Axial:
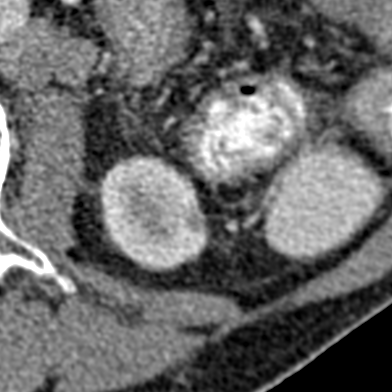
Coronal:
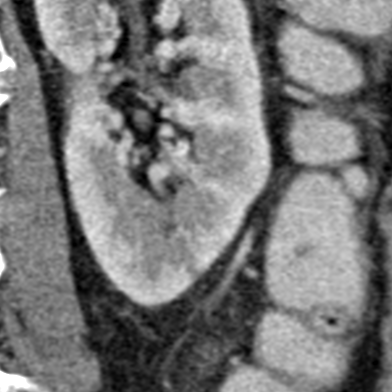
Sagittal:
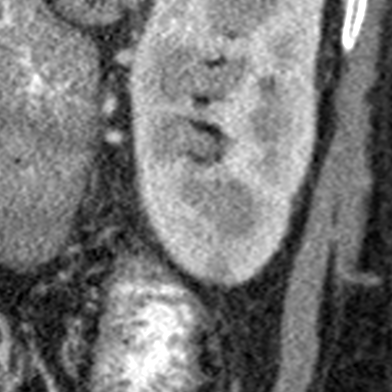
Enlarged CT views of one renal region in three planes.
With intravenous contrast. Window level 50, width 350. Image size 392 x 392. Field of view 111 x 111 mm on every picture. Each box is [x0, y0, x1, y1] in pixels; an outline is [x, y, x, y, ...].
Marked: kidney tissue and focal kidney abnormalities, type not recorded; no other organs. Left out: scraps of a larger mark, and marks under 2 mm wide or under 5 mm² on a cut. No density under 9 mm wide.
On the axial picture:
Left kidney [96, 150, 212, 271], at the level of its lower third.
[{"finding": "focal lesion", "kidney": "left", "site": "lateral part", "size": "0.6 x 0.4 cm", "location": "[185, 213, 207, 235]"}]
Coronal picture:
The left renal parenchyma is at [32, 0, 275, 314] (cut off by the picture's edge).
[{"finding": "focal lesion", "kidney": "left", "notes": "under 5 mm on this cut", "location": "[184, 265, 205, 279]"}]
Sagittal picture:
Left kidney [127, 0, 327, 289] (cut off by the picture's edge).
[{"finding": "focal lesion", "kidney": "left", "site": "lower third", "location": "[210, 265, 234, 279]"},
{"finding": "focal lesion", "kidney": "left", "site": "posterior part", "location": "[255, 83, 279, 98]"}]
The focal lesion at [185, 213, 207, 235] (axial), [184, 265, 205, 279] (coronal) and [210, 265, 234, 279] (sagittal) is one and the same: left kidney, lateral lower third, 0.6 x 0.4 cm on the axial cut.